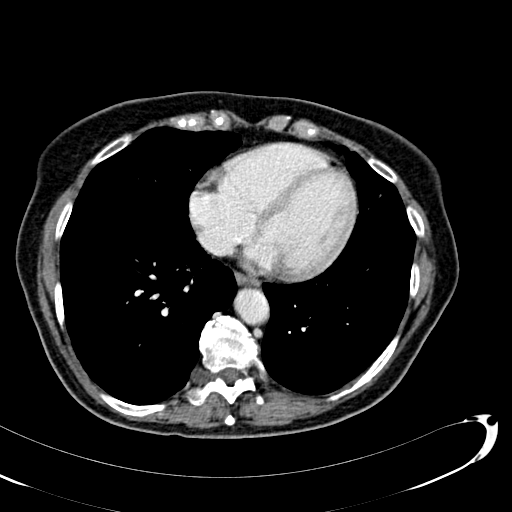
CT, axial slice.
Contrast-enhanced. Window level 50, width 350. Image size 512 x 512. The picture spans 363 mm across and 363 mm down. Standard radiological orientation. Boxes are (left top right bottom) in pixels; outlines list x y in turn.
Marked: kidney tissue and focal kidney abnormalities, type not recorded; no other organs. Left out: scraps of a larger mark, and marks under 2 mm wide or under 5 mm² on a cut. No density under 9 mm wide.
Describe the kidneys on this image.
No kidney is on this slice, which lies roughly 8 cm above the level of the kidneys.